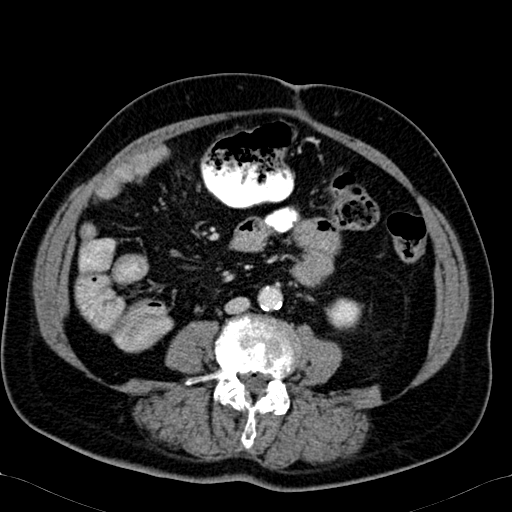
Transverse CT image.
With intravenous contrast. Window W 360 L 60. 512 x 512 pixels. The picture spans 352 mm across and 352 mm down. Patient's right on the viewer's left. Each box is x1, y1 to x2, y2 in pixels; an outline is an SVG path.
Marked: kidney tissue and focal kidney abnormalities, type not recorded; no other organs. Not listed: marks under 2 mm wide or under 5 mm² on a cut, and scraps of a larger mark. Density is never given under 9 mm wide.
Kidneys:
No right kidney on this image. Left kidney x1=328 y1=298 x2=361 y2=326; the slice crosses its lower third.
No focal abnormality is marked in the left kidney on this image.